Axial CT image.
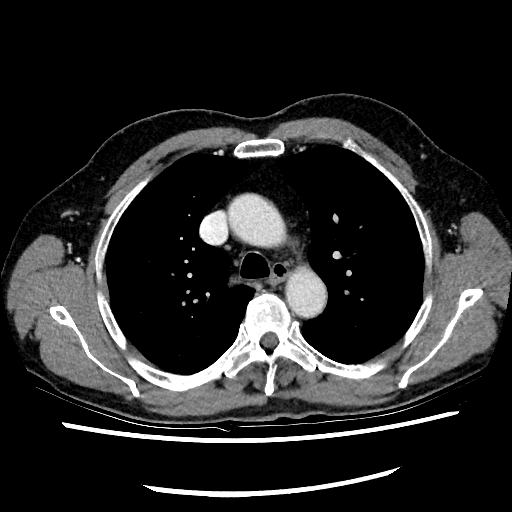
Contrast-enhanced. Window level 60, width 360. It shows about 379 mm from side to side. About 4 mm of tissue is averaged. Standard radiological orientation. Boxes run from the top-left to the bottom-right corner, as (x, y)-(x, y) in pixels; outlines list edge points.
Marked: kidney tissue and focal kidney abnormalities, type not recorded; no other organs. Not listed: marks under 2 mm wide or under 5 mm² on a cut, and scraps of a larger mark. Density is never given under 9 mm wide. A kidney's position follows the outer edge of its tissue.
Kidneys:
The slice lies above the level of the kidneys, by about 20 cm; no kidney tissue is cut.